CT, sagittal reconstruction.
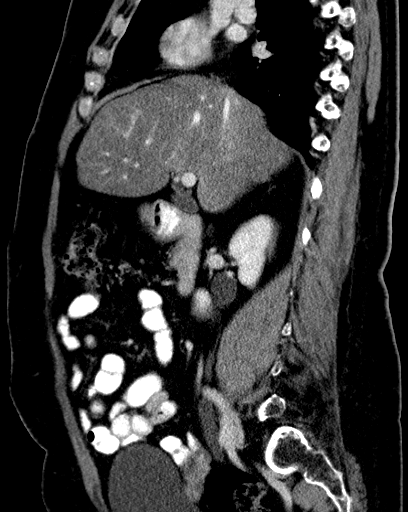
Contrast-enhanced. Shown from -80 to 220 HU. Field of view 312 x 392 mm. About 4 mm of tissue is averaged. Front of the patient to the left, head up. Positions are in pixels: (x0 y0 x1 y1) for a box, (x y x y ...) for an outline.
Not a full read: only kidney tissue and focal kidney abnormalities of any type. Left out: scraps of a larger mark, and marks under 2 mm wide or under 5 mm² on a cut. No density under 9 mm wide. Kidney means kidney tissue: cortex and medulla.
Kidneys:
Right kidney tissue: in two parts, outline (200 290 205 291 209 296 209 305 205 314 197 314 195 311 196 306 194 301 194 295 197 291) and outline (259 216 266 216 275 220 272 240 270 243 270 247 266 253 265 260 256 283 253 286 246 286 241 282 239 278 239 266 237 264 236 259 230 254 229 247 235 234 244 225).
No focal abnormality is marked in the right kidney on this image.